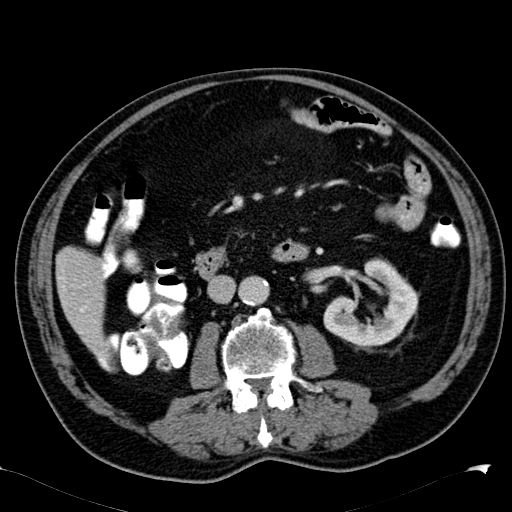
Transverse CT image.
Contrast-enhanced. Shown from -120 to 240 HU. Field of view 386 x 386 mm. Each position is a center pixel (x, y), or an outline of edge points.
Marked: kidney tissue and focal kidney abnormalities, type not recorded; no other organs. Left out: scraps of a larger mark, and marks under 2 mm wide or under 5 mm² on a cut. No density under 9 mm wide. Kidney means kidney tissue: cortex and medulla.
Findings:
The right kidney is absent. Left kidney tissue: outline (378, 259) (389, 263) (401, 275) (402, 278) (414, 289) (416, 297) (418, 298) (418, 305) (416, 306) (414, 316) (407, 323) (405, 329) (393, 341) (388, 342) (387, 344) (377, 346) (358, 346) (353, 344) (352, 342) (344, 340) (343, 338) (337, 336) (336, 334) (326, 329) (324, 325) (324, 314) (326, 308) (334, 298) (345, 296) (355, 302) (355, 309) (353, 313) (354, 315) (363, 324) (373, 324) (377, 318) (383, 316) (387, 306) (389, 305) (389, 294) (387, 293) (387, 290) (384, 285) (366, 275) (365, 272) (365, 264) (371, 260).
The left kidney shows no marked abnormality here.